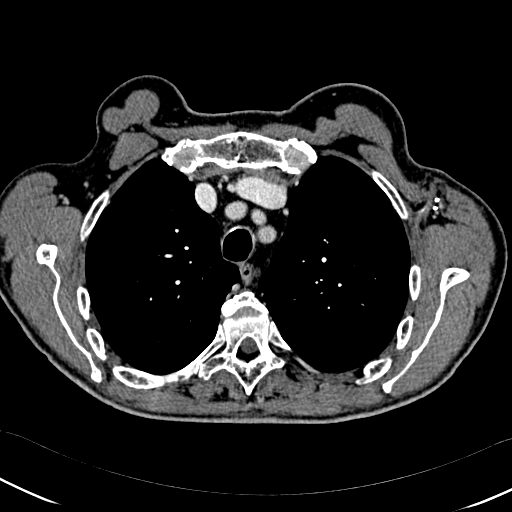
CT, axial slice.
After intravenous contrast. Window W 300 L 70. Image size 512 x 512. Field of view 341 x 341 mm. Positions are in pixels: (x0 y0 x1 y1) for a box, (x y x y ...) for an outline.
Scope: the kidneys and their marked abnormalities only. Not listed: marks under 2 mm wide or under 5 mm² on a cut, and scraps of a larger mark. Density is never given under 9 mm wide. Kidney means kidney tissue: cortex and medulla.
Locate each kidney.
This slice is roughly 19 cm above the level of the kidneys and shows no kidney.
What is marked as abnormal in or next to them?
None.